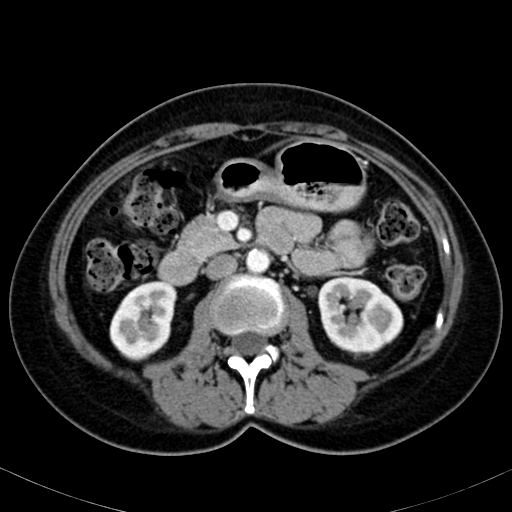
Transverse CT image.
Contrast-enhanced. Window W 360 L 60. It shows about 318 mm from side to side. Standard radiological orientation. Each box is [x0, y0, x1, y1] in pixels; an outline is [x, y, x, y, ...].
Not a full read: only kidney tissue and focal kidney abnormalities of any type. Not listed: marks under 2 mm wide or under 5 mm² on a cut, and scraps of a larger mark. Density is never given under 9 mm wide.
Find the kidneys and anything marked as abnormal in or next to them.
Right kidney [108, 280, 178, 361], cut through its lower pole. Left kidney [317, 275, 406, 354].
Left renal lesion, at [353, 352, 362, 361]; only its edge is cut here.
No lesion is recorded in the right kidney on this cut.